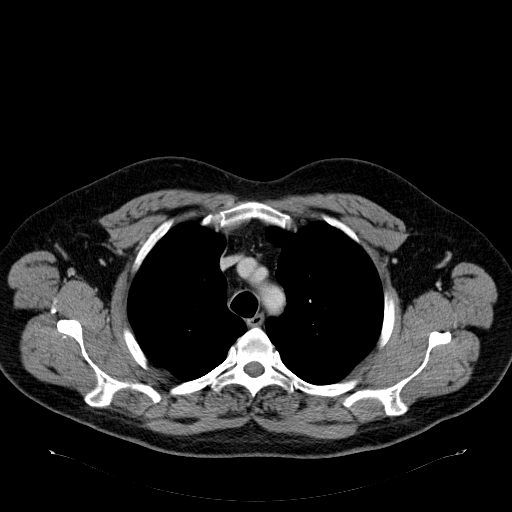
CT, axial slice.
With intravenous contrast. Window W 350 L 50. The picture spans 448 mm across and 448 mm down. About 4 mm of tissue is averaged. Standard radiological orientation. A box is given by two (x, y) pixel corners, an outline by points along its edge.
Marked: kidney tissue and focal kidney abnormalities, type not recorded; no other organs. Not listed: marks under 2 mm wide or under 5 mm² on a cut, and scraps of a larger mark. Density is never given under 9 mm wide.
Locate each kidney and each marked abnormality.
No kidney is on this slice, which lies roughly 23 cm above the level of the kidneys.